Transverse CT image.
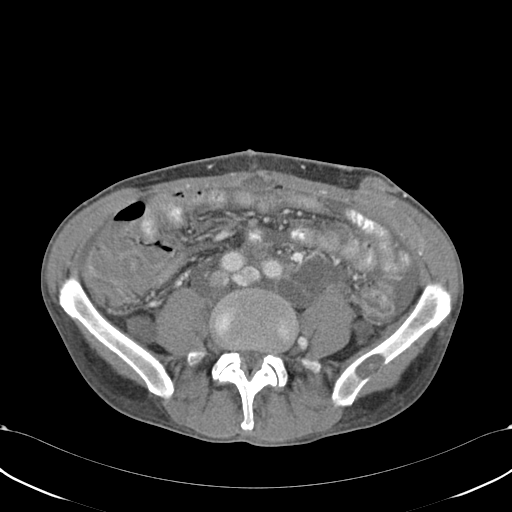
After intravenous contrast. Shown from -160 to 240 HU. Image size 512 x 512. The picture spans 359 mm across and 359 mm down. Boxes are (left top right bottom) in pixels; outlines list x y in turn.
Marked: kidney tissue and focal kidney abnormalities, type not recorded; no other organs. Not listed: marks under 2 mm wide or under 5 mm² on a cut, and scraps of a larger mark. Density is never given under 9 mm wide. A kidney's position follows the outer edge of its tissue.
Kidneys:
The slice lies below the level of the kidney, by less than 3 cm; no kidney tissue is cut.